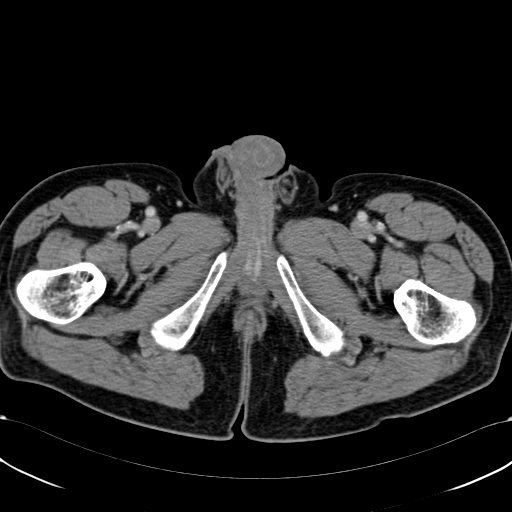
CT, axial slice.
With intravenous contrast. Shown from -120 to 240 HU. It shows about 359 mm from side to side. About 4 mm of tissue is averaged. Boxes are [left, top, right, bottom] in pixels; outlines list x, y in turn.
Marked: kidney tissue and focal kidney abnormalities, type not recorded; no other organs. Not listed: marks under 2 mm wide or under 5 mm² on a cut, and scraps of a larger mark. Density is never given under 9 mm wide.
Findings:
This slice is roughly 21 cm below the level of the kidneys and shows no kidney.